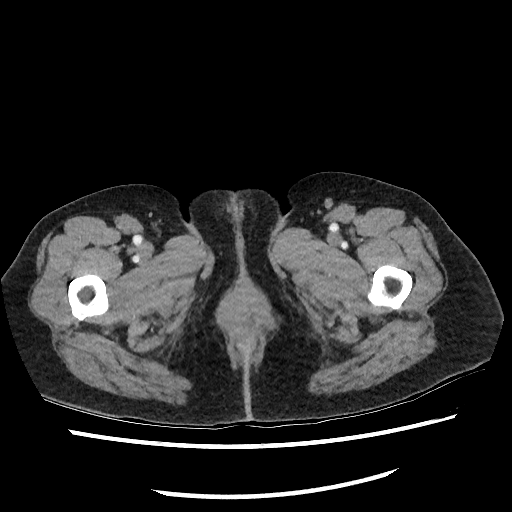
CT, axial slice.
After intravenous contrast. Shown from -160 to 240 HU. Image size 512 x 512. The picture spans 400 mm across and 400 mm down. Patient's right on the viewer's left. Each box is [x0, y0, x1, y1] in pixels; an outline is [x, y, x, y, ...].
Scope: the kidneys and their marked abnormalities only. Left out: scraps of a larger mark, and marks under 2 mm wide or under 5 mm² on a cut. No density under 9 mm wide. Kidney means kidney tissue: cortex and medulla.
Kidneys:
The slice lies below the level of the kidneys, by roughly 21 cm; no kidney tissue is cut.